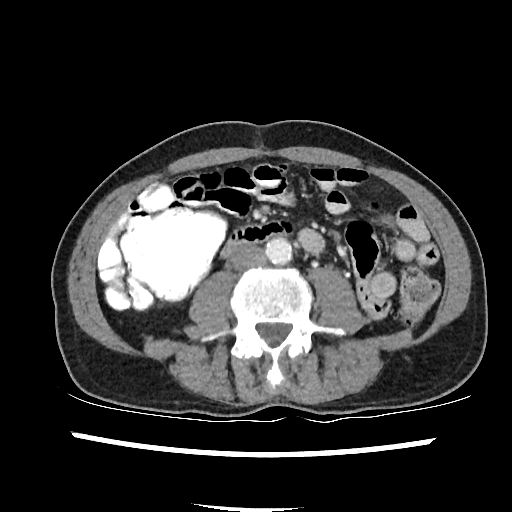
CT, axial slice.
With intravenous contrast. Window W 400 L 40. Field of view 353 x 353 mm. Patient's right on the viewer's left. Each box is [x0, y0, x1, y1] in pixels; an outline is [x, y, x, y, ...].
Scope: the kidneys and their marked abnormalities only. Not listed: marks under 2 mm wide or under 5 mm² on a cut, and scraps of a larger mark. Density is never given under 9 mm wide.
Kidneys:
This slice is less than 3 cm below the level of the kidneys and shows no kidney.